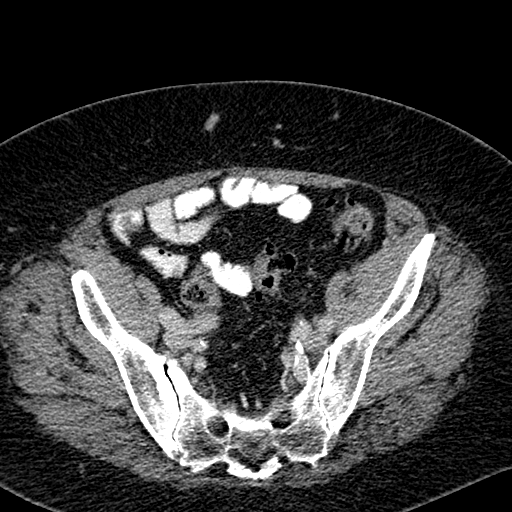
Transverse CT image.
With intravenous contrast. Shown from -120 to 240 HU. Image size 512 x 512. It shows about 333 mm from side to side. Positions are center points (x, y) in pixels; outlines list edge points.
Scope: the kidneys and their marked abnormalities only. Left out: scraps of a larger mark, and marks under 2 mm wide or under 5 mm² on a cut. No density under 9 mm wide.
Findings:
No kidney is on this slice, which lies roughly 9 cm below the level of the kidneys.